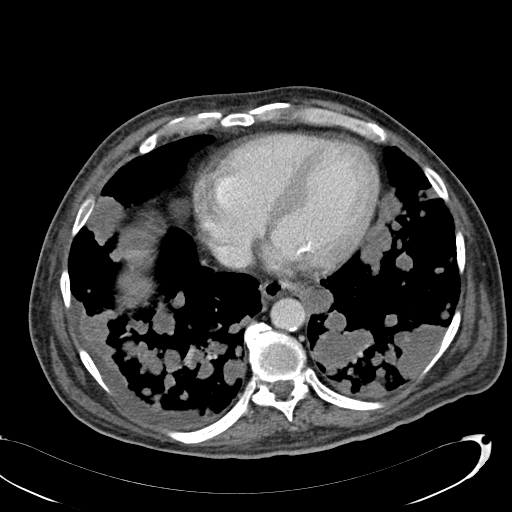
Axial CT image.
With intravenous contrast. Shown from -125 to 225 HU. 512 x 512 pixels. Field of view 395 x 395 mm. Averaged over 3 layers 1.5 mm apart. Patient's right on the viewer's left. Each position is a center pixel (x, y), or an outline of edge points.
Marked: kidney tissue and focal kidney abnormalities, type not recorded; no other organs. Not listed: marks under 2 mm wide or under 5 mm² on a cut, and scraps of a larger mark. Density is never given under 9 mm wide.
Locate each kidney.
This slice is roughly 6 cm above the level of the kidneys and shows no kidney.
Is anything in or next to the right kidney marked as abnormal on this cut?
No.
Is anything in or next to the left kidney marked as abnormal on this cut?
No.